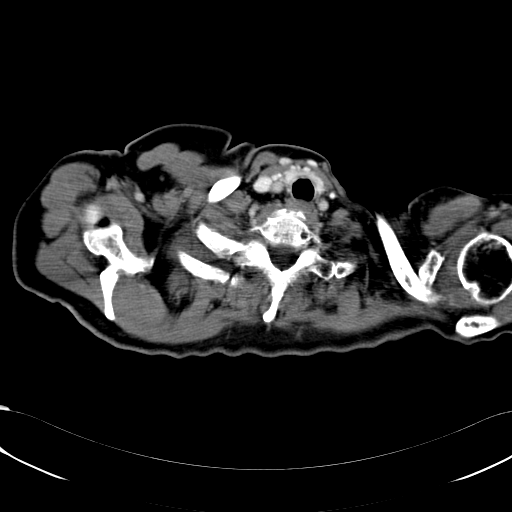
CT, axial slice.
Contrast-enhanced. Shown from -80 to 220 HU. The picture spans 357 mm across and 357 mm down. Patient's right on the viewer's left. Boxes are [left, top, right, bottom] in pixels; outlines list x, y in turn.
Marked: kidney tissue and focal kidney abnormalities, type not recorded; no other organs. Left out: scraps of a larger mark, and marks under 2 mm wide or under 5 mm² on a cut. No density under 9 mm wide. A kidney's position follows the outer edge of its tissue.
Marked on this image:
The slice lies above the level of the kidneys, by about 28 cm; no kidney tissue is cut.